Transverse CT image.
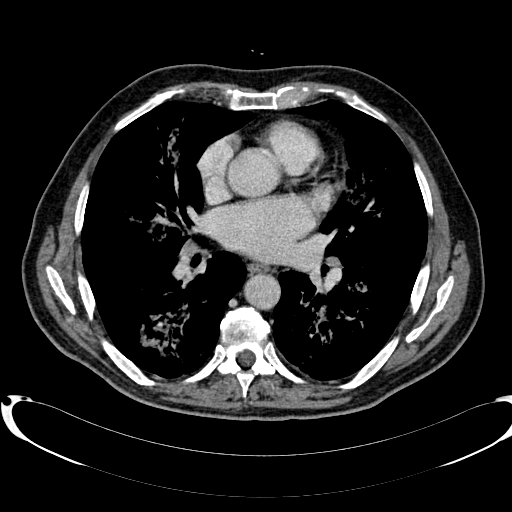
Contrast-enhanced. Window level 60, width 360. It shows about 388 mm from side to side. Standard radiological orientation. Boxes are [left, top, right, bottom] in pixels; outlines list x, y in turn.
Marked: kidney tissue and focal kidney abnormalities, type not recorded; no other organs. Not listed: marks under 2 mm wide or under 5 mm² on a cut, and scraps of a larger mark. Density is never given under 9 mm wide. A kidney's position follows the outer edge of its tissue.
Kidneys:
This slice is about 15 cm above the level of the kidneys and shows no kidney.